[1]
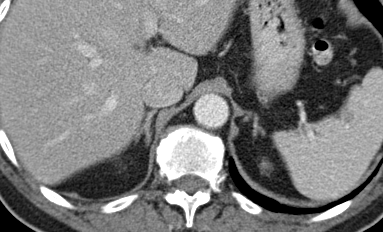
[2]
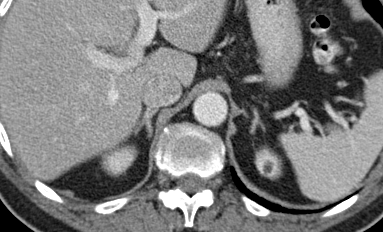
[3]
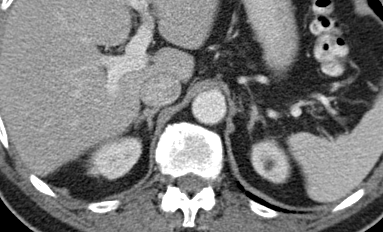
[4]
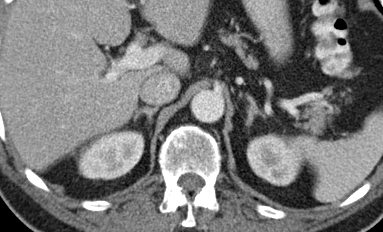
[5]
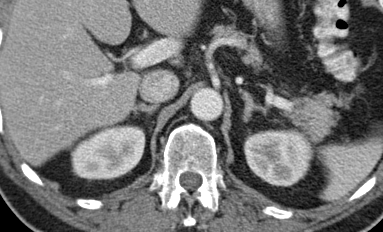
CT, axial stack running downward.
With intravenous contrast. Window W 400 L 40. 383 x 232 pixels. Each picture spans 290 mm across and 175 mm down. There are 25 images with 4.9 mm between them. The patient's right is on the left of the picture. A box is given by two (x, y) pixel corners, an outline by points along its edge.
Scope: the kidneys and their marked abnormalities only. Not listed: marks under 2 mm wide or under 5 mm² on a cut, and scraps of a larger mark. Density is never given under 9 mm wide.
Left kidney: first seen on image 2. Right kidney: first seen on image 2. Image 2: right kidney (101, 146)-(138, 176) and left kidney (253, 146)-(283, 180). The left kidney has a lesion of 11 by 9 mm, upper third, seen from image 2 to 3; on image 2 it is at (261, 159)-(275, 175); average density -5 HU, lower than the kidney tissue beside it (about 95 HU).
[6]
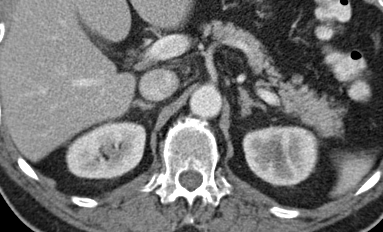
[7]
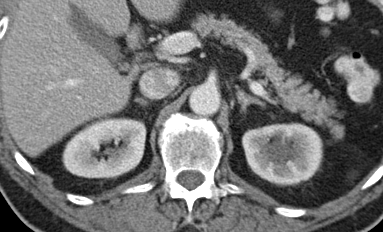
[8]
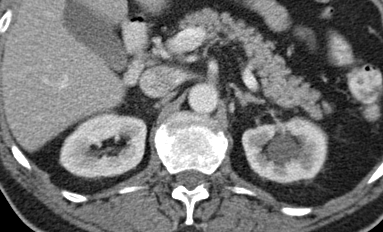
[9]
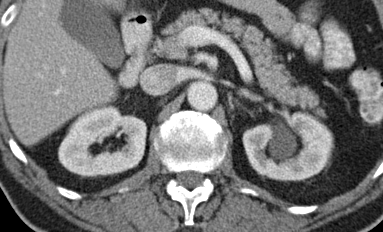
Image 9: right kidney (56, 105)-(149, 179) and left kidney (241, 111)-(334, 183). No lesion is marked on images 6 to 9.
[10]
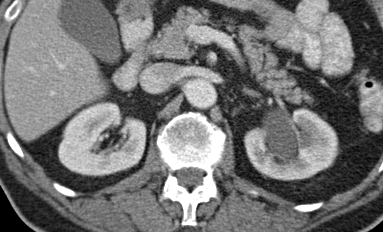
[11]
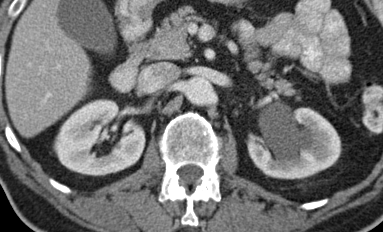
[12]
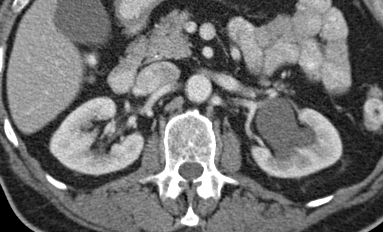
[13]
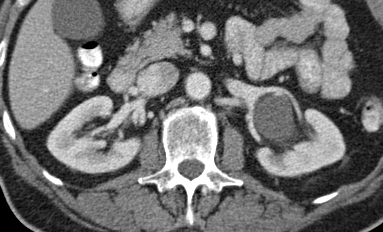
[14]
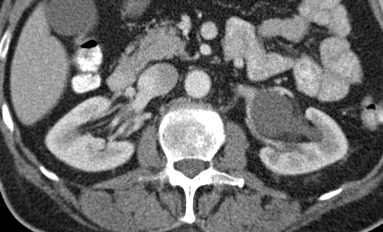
Image 11: right kidney (52, 98)-(147, 177) and left kidney (247, 106)-(342, 181). No lesion is marked on images 10 to 14.
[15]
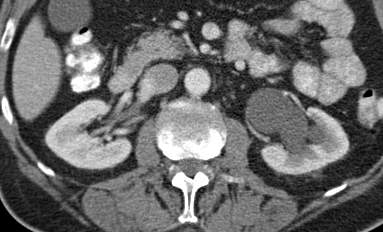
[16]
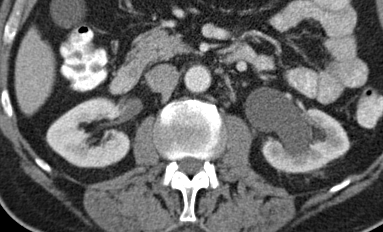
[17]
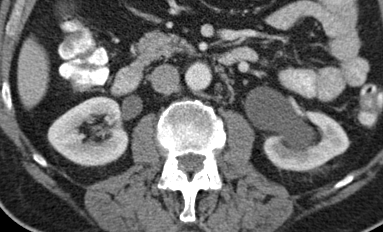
Image 15: right kidney (44, 97)-(133, 171) and left kidney (259, 106)-(351, 176). Images 15 to 17: no lesion recorded.
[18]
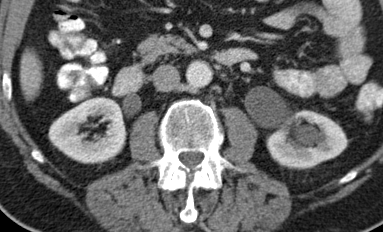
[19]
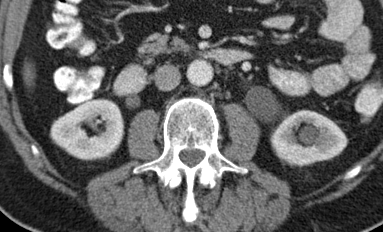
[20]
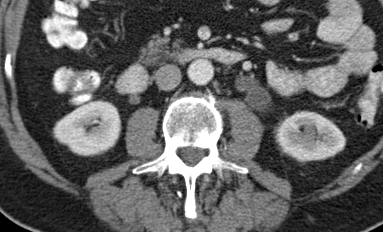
Image 19: right kidney (48, 96)-(126, 162) and left kidney (270, 109)-(349, 167). No lesion is marked on images 18 to 20.
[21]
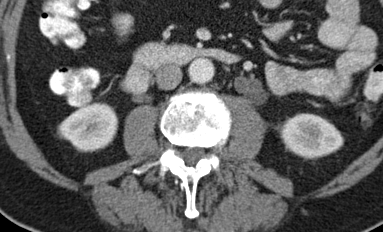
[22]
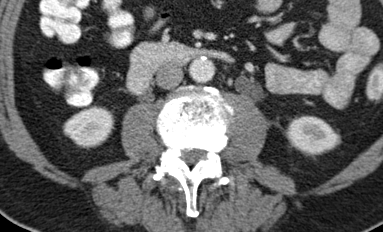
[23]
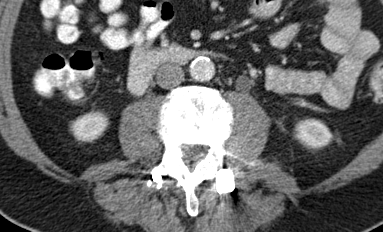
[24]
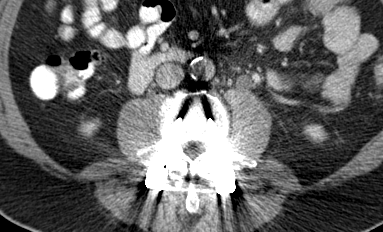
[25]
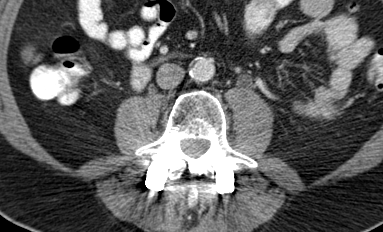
Images 21 to 25: no lesion recorded. The left kidney ends on image 24. Right kidney: last seen on image 24.
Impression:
The right kidney measures about 12 cm from pole to pole (tissue volume about 180 mL), with no marked lesions.
The left kidney measures about 12.5 cm from pole to pole (tissue volume about 150 mL), with one marked lesion.